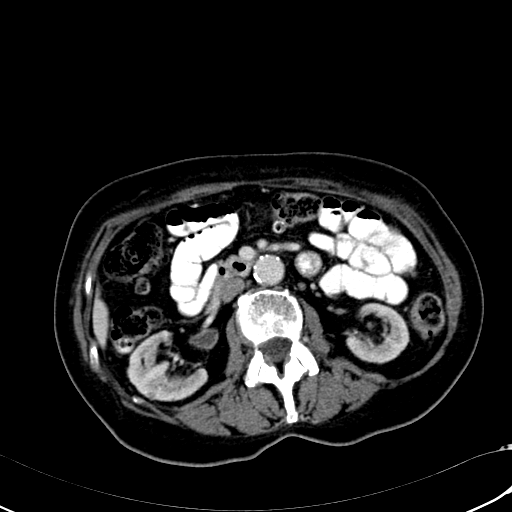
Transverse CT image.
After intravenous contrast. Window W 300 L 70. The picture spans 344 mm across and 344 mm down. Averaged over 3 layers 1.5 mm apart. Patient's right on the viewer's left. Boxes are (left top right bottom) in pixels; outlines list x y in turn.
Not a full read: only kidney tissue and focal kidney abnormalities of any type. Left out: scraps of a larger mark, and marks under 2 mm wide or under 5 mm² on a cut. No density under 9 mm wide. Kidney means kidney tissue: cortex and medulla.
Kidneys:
The right renal parenchyma is at (125 329 208 403), at the level of its middle third. The left renal parenchyma is at (345 300 411 365).
| Finding and side | Description | Size on this cut | Attenuation | Position |
|---|---|---|---|---|
| lesion, right kidney | seen only at its margin on this cut | - | - | (149 395 155 401) |